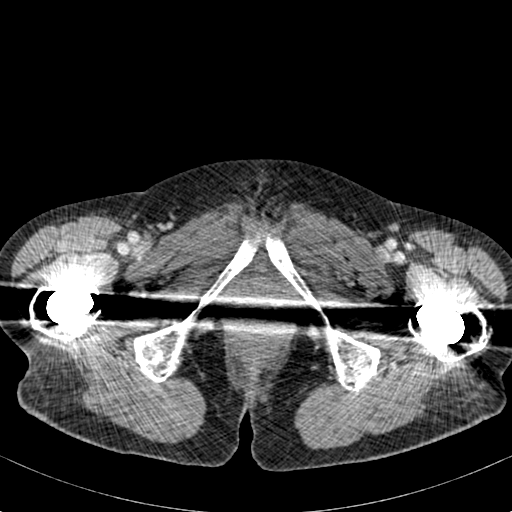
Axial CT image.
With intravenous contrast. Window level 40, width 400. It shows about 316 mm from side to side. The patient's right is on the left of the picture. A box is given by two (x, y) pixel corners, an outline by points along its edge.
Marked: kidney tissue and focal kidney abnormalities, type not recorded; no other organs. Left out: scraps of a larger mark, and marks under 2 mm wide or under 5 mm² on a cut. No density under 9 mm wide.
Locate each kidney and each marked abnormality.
This slice is roughly 21 cm below the level of the kidneys and shows no kidney.